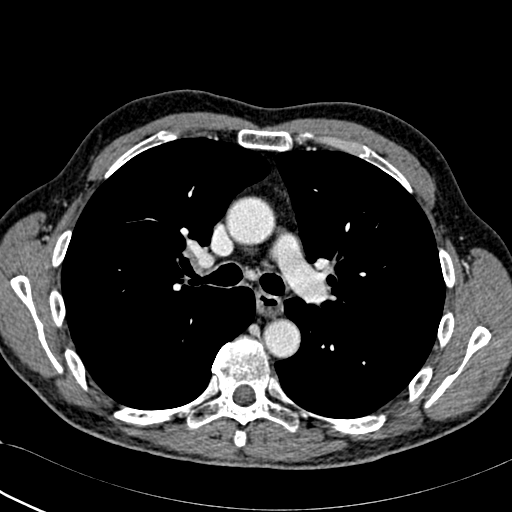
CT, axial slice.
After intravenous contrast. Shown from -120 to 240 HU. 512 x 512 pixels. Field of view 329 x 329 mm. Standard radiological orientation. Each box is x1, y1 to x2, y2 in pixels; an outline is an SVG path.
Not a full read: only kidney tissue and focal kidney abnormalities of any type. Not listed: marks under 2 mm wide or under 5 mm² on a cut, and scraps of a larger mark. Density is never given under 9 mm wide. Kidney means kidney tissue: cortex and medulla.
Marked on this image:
This slice is roughly 16 cm above the level of the kidney and shows no kidney.